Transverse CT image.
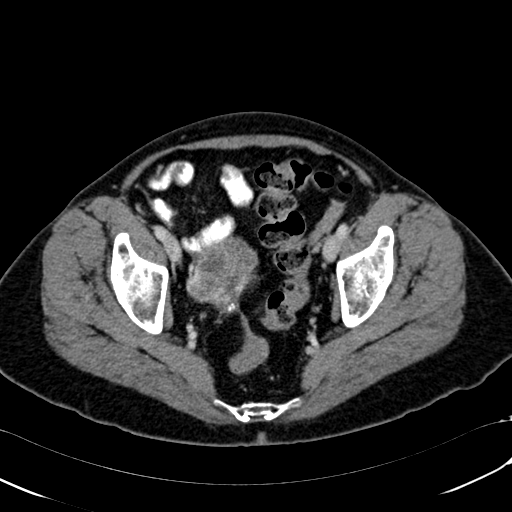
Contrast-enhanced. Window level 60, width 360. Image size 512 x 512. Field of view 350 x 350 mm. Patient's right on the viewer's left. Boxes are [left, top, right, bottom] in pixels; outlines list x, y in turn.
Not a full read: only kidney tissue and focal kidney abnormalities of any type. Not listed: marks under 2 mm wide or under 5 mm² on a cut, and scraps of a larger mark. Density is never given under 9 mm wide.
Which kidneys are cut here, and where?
No kidney is on this slice, which lies about 12 cm below the level of the kidneys.
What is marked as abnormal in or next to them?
None.